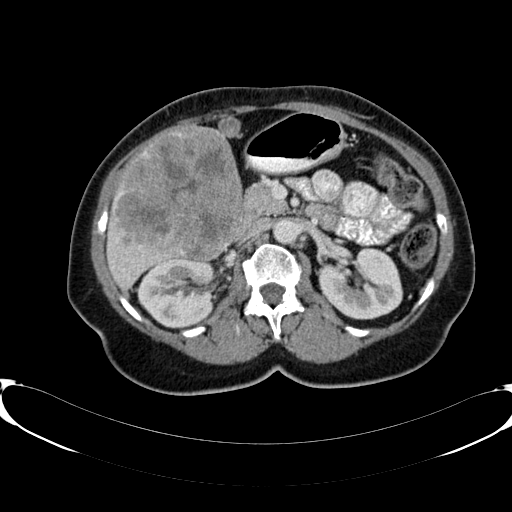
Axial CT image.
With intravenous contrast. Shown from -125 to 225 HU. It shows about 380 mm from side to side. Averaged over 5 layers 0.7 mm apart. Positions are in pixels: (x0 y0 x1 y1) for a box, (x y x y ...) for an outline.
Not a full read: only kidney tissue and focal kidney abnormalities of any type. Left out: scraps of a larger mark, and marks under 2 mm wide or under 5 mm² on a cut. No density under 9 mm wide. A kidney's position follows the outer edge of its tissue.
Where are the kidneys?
Right kidney tissue: (136 258 221 330), at the level of its mid portion. The left renal parenchyma is at (317 246 405 321); the slice crosses its mid portion.
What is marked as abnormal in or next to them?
No focal abnormality is recorded in either kidney on this cut.